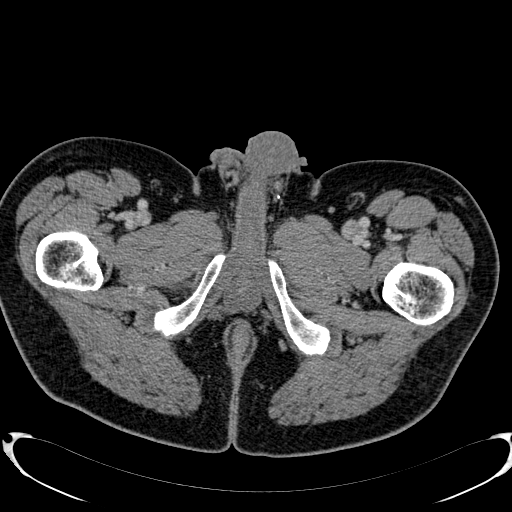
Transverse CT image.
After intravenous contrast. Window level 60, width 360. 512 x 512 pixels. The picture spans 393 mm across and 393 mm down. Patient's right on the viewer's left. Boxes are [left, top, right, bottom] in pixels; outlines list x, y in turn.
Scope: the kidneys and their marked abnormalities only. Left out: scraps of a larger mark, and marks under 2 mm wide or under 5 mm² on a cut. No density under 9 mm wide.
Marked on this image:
No kidney is on this slice, which lies about 23 cm below the level of the kidneys.